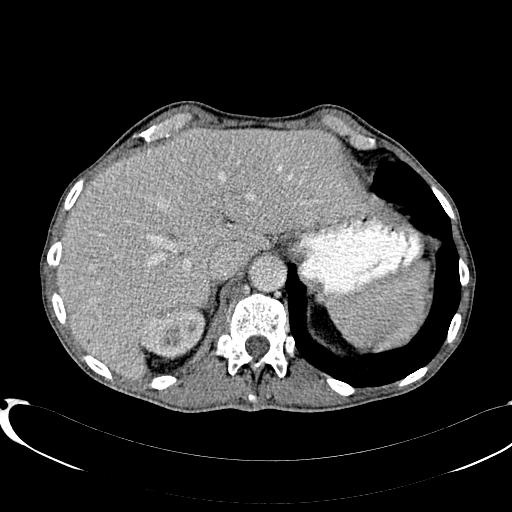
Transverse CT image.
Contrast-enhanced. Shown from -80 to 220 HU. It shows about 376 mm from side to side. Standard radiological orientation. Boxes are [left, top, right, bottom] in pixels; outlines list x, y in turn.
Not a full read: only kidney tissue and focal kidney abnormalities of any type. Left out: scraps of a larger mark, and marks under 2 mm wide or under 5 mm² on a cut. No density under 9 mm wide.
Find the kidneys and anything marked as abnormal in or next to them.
Right kidney [140, 306, 206, 358]. This cut lies at the very end of the left kidney.
The right kidney shows no marked focal abnormality here.